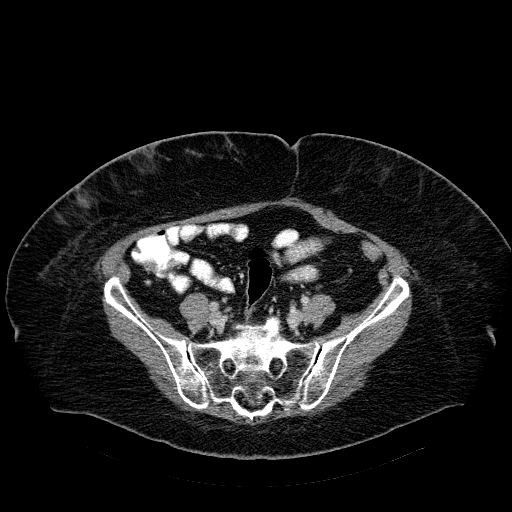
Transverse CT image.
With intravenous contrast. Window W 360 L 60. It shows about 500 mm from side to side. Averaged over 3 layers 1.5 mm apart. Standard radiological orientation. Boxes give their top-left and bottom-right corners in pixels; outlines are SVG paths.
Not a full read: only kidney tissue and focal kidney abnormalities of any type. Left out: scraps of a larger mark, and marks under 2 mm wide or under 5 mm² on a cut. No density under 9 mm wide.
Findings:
The slice lies below the level of the kidneys, by roughly 10 cm; no kidney tissue is cut.